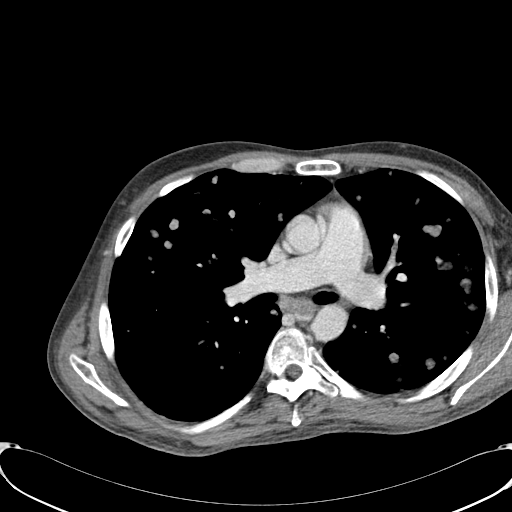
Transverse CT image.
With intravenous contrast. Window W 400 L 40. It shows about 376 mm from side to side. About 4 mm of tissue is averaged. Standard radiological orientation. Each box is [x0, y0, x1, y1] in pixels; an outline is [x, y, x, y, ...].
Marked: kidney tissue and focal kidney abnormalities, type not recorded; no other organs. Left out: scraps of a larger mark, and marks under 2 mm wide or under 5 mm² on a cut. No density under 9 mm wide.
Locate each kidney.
The slice lies above the level of the kidneys, by roughly 16 cm; no kidney tissue is cut.
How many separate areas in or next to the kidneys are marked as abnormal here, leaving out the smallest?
None.